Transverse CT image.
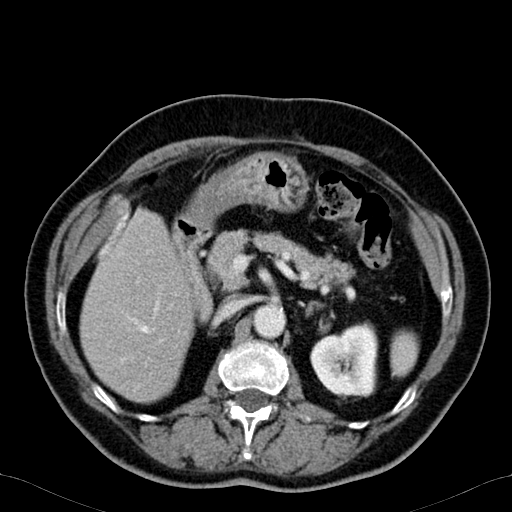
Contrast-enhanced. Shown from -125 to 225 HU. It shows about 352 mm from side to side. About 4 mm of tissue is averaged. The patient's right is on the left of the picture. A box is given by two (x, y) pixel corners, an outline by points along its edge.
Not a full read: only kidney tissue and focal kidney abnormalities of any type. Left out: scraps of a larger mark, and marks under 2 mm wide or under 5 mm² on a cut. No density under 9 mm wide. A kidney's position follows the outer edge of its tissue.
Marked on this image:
The right kidney is not seen on this cut. Left kidney tissue: outline (359, 324) (371, 325) (375, 330) (377, 339) (375, 382) (371, 388) (373, 391) (370, 391) (365, 395) (359, 396) (336, 395) (329, 391) (320, 381) (315, 369) (311, 364) (311, 354) (316, 345) (321, 340) (329, 336) (339, 335) (349, 327); the slice crosses its upper pole.